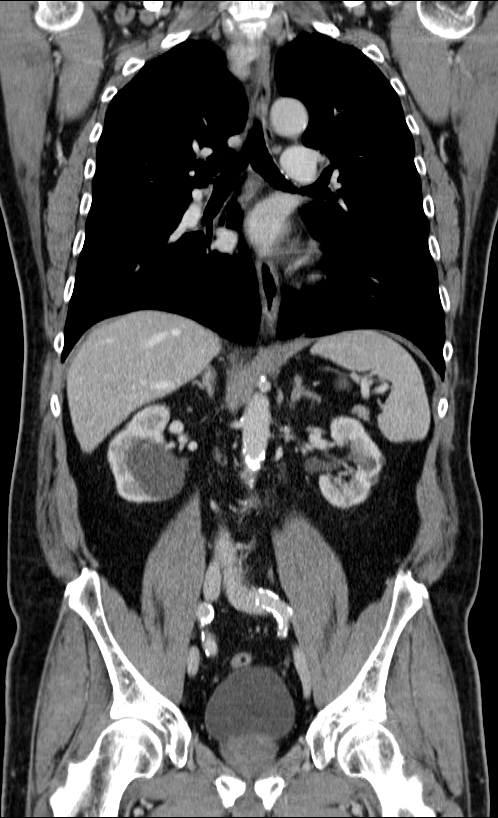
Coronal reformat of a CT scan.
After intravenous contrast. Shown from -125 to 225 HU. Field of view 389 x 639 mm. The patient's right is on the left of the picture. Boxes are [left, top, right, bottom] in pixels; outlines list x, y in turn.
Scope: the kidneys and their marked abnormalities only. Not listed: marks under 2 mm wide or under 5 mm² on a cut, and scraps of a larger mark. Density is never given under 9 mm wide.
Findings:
Right kidney tissue: outline [155, 405, 162, 406, 168, 411, 167, 422, 164, 427, 165, 443, 158, 442, 146, 445, 142, 442, 140, 442, 125, 452, 125, 457, 132, 476, 150, 495, 159, 500, 146, 503, 133, 503, 121, 495, 116, 488, 116, 480, 113, 473, 113, 467, 108, 460, 108, 449, 113, 439, 120, 431, 126, 430, 128, 428, 130, 421, 137, 413, 148, 407]. The left renal parenchyma is at [318, 415, 383, 511].
| Finding and side | Description | Size on this cut | Attenuation | Position |
|---|---|---|---|---|
| abnormality, right kidney | only its edge is cut here | - | - | [109, 463, 114, 469] |
| abnormality, right kidney | only its edge is cut here | - | - | [114, 431, 119, 437] |
| abnormality, right kidney | lateral part | 5 by 3 mm | - | [122, 424, 130, 431] |
| abnormality, right kidney | medial lower pole | 54 by 38 mm | average density 10 HU, near water density, hypodense to the adjacent parenchyma (85 HU) | outline [139, 442, 143, 442, 147, 445, 161, 442, 168, 447, 176, 456, 185, 475, 185, 483, 181, 493, 176, 494, 171, 499, 156, 498, 149, 495, 132, 477, 125, 459, 125, 451] |
| abnormality, left kidney | mid portion | 13 by 12 mm | average density 20 HU, close to water in density | [361, 456, 377, 472] |
| abnormality, left kidney | lateral part | 9 by 6 mm | - | [370, 473, 381, 485] |
| abnormality, left kidney | - | 6 by 6 mm | - | [377, 456, 387, 466] |